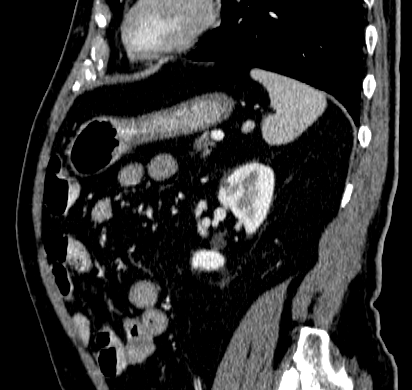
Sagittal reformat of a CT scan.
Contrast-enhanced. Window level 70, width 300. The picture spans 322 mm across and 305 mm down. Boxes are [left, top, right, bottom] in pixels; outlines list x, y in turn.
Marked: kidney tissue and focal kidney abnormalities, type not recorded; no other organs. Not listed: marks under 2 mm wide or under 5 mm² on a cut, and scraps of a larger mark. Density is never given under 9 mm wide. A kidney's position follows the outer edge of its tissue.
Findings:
Left kidney tissue: in two parts, outline [203, 249, 207, 251, 217, 251, 223, 259, 223, 265, 218, 269, 202, 269, 200, 267, 194, 267, 193, 257] and outline [244, 163, 263, 163, 265, 165, 268, 165, 272, 169, 274, 176, 273, 196, 271, 203, 269, 205, 267, 215, 259, 227, 252, 233, 244, 229, 241, 222, 236, 219, 230, 209, 224, 204, 222, 204, 219, 199, 219, 190, 221, 188, 225, 188, 228, 185, 226, 182, 223, 182, 223, 179, 226, 180, 239, 165, 242, 165].
[{"finding": "lesion", "kidney": "left", "site": "anterior upper pole", "size": "6 x 5 mm", "location": "[221, 181, 230, 189]"}]